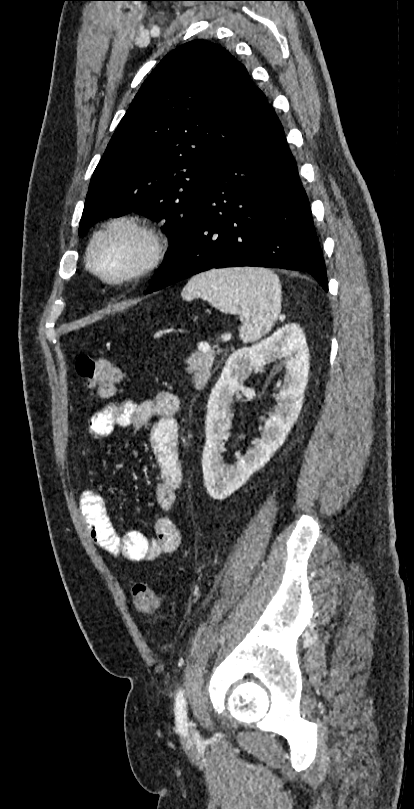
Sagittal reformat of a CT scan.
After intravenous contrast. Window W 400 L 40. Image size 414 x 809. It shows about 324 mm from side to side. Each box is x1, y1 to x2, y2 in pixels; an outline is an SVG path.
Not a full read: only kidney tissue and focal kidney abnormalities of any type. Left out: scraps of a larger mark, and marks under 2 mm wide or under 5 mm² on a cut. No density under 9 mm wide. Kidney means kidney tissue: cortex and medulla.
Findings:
The left renal parenchyma is at x1=201 y1=322 x2=311 y2=501.
No focal abnormality is marked in the left kidney on this image.